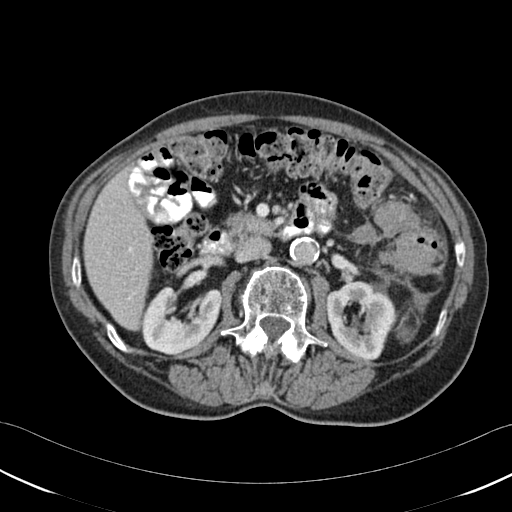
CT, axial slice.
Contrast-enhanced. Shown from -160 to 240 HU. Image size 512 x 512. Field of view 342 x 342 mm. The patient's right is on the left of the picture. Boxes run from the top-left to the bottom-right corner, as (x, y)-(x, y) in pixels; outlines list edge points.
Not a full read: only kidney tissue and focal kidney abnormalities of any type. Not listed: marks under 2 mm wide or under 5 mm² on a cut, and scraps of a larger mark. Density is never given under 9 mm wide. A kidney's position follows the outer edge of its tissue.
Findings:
Right kidney tissue: (140, 285)-(224, 357), at the level of its middle third. Left kidney (325, 280)-(395, 362).
No focal lesion is recorded in the left kidney on this cut.